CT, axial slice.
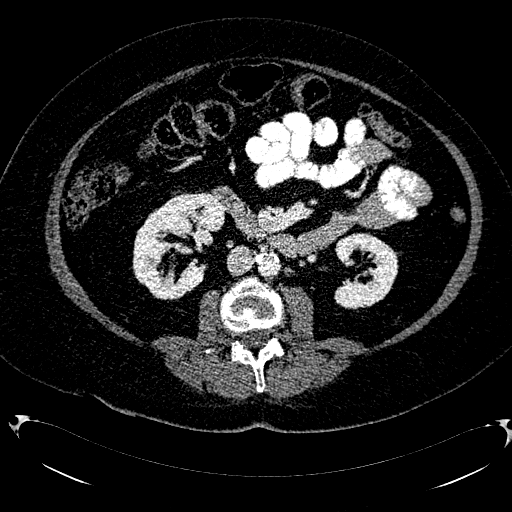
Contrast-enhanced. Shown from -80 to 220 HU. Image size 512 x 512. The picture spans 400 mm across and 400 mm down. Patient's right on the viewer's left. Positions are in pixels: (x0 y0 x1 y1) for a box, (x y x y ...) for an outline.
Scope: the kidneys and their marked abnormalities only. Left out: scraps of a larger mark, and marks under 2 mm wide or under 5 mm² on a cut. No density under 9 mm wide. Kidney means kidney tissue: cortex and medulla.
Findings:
The right renal parenchyma is at (132 193 225 301). Left kidney (333 232 400 310).
No abnormality is recorded in either kidney on this cut.